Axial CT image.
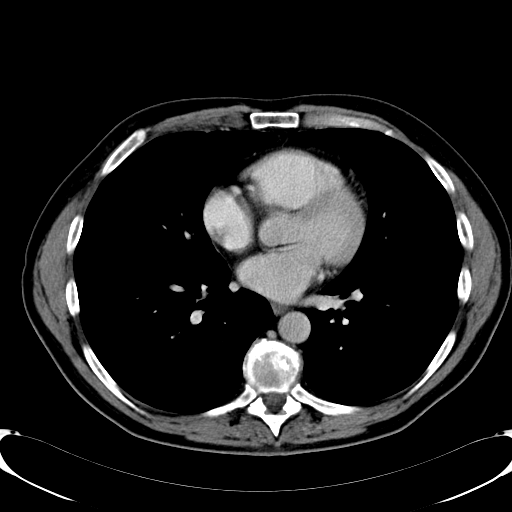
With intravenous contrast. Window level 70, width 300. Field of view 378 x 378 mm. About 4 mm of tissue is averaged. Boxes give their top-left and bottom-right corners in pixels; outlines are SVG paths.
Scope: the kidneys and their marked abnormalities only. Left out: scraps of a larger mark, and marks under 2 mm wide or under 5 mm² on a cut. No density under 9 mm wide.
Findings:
This slice is about 12 cm above the level of the kidney and shows no kidney.